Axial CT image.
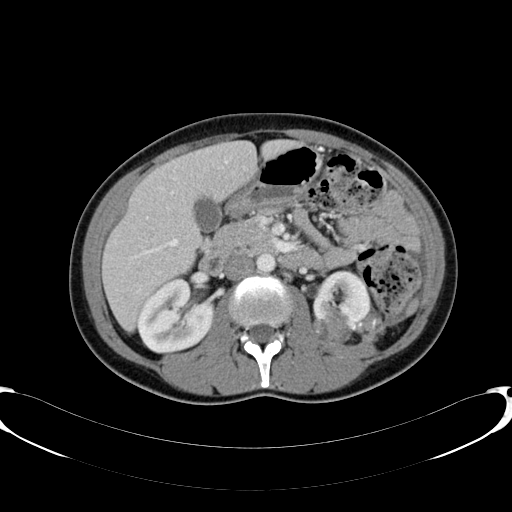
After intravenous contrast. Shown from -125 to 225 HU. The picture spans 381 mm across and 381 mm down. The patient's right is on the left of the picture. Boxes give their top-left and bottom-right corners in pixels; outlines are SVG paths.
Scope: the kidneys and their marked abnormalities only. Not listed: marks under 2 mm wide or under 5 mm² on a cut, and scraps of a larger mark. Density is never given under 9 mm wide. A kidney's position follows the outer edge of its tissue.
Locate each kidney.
Right kidney tissue: outline M175 280H183L188 284L190 289L188 300L179 309L180 316L182 318L195 305H203L210 303L213 306L211 325L208 332L202 339L197 344L189 348L168 353L154 352L145 343L139 333V322L142 310L147 301L154 294L164 285Z, cut through its interpolar region. Left kidney tissue: outline M338 272H347L357 276L364 284L369 298V309L366 315L360 321L357 322L353 328L349 324L345 322L346 319L342 318L337 313H330L323 317L322 319H315L314 302L317 297L319 289L328 277Z.
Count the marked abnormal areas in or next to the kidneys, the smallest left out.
Two.
- 28 x 23 mm focal abnormality of the left kidney, posterior part, at x1=313 y1=312 x2=353 y2=345; attenuation near 60 HU, darker than the nearby kidney tissue (about 140 HU).
- Focal abnormality of the left kidney, 24 x 17 mm, at x1=355 y1=310 x2=383 y2=343; about 70 HU inside, hypodense to the adjacent parenchyma (165 HU).
No focal abnormality is recorded in the right kidney on this cut.